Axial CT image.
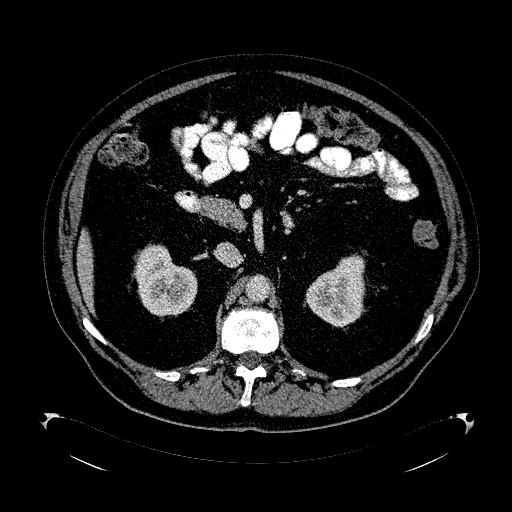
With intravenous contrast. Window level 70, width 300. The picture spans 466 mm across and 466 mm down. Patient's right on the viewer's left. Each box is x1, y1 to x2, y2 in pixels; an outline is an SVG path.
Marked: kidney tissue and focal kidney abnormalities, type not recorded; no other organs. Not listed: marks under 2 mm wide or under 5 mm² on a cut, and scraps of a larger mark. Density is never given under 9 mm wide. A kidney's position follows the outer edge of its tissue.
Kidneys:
The right renal parenchyma is at x1=134 y1=242 x2=199 y2=318. Left kidney tissue: x1=304 y1=254 x2=367 y2=328.
No focal abnormality is marked in either kidney on this image.